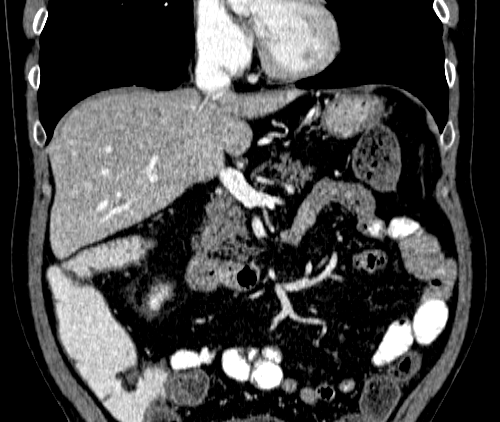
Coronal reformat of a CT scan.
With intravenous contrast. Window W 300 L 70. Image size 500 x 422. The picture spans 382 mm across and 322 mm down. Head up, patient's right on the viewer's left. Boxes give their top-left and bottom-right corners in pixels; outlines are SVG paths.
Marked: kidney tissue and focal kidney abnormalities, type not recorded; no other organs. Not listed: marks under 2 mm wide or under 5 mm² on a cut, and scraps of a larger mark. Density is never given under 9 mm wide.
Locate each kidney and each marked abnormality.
Right kidney tissue: outline M160 283H170L171 287L170 296L161 305L158 310H149L148 306L149 295L152 293L154 287Z. No left kidney on this image.
No focal abnormality is marked in the right kidney on this image.